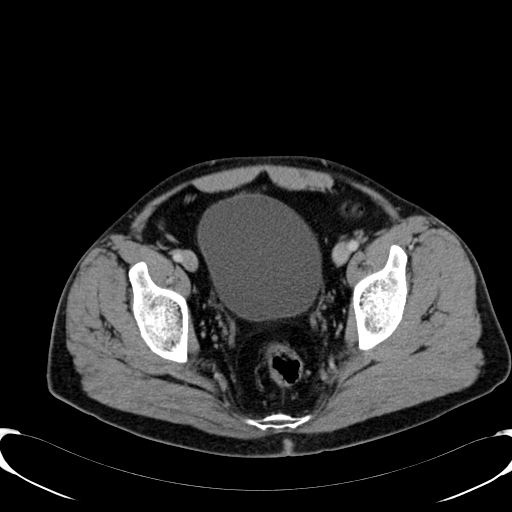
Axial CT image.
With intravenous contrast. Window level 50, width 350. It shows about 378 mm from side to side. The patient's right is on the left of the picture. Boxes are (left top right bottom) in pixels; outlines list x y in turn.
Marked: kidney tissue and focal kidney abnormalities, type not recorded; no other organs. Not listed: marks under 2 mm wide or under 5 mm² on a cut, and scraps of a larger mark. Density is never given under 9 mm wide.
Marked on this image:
This slice is about 11 cm below the level of the kidney and shows no kidney.